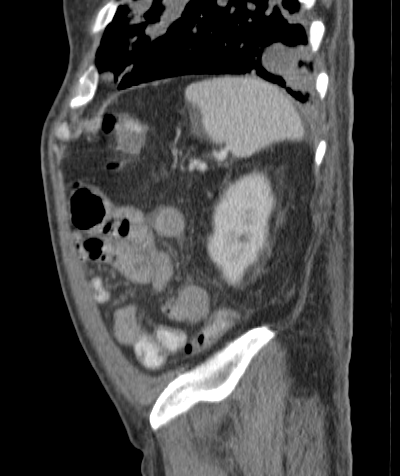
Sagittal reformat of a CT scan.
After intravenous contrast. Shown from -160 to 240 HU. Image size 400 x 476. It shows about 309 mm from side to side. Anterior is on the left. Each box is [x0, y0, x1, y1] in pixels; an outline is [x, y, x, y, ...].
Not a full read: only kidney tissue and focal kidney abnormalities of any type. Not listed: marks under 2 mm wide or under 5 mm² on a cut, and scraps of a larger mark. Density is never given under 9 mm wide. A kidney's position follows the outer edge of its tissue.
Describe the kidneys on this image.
The left renal parenchyma is at [205, 171, 276, 287].
Lesion of the left kidney, 5 x 4 mm, at [238, 234, 247, 242].